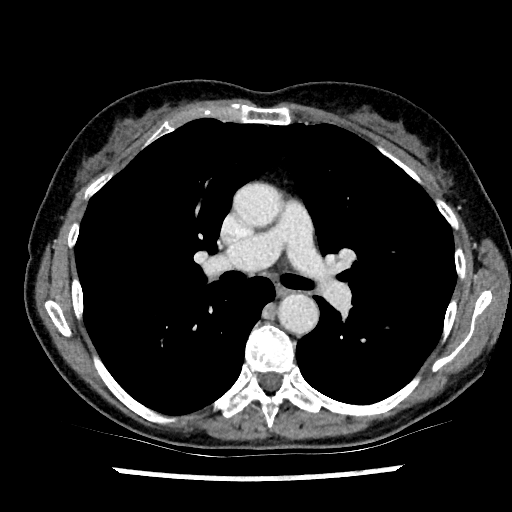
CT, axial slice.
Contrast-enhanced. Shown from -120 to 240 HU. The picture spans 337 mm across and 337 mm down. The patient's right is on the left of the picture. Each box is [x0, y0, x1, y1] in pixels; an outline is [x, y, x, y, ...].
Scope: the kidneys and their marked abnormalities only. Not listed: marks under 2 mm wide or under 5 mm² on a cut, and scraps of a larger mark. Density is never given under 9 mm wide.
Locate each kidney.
This slice is about 15 cm above the level of the kidneys and shows no kidney.
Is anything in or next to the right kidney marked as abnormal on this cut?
No.
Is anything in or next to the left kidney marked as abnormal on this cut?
No.